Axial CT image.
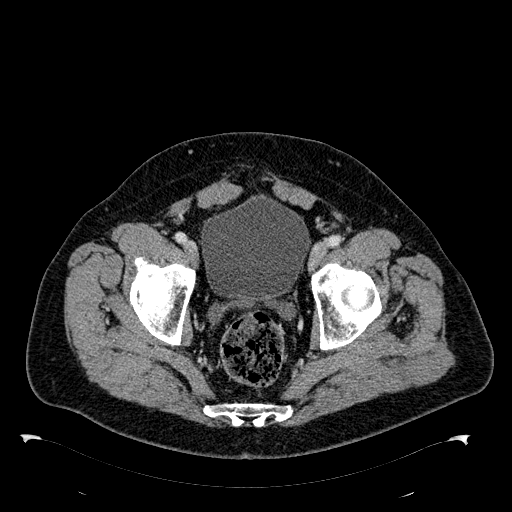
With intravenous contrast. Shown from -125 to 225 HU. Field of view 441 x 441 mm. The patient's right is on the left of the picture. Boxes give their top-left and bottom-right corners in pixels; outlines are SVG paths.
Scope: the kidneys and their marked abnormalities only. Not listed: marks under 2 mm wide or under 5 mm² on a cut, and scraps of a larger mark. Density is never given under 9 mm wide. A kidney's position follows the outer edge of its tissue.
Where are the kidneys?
This slice is roughly 16 cm below the level of the kidneys and shows no kidney.
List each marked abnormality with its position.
None.